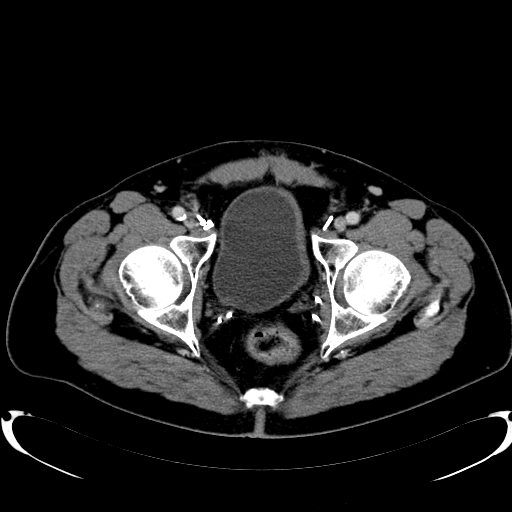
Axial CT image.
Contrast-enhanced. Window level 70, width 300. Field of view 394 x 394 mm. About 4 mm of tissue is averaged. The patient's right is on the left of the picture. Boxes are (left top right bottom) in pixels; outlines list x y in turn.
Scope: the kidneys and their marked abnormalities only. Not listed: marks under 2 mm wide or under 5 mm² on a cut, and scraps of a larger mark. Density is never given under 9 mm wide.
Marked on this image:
This slice is about 17 cm below the level of the kidneys and shows no kidney.